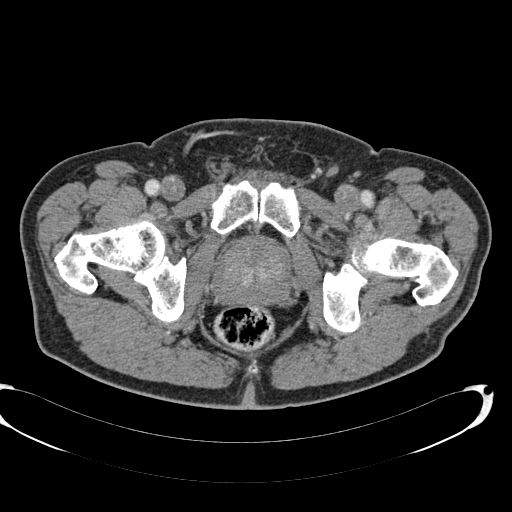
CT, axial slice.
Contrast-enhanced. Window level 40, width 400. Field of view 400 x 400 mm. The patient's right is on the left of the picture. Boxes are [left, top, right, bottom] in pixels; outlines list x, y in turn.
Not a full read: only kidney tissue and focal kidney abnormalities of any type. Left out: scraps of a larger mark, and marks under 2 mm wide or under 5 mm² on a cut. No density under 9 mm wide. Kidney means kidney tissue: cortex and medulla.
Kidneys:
The slice lies below the level of the kidney, by about 19 cm; no kidney tissue is cut.